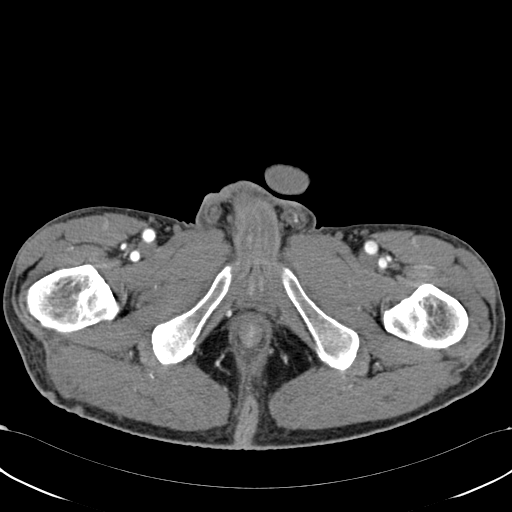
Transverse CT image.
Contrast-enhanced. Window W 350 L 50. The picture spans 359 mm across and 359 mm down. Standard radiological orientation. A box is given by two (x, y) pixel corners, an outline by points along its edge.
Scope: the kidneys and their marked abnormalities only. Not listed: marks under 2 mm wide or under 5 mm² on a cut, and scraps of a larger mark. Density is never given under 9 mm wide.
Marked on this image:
The slice lies below the level of the kidney, by roughly 21 cm; no kidney tissue is cut.